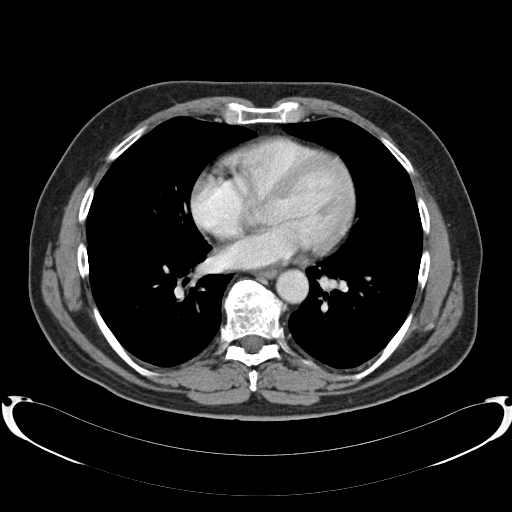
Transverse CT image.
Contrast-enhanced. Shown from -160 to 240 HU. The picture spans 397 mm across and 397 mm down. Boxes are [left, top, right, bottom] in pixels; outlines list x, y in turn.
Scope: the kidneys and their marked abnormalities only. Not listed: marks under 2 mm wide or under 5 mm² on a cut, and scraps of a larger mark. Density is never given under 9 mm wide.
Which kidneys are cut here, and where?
The slice lies above the level of the kidneys, by about 12 cm; no kidney tissue is cut.
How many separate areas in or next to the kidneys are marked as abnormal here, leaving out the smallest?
None.